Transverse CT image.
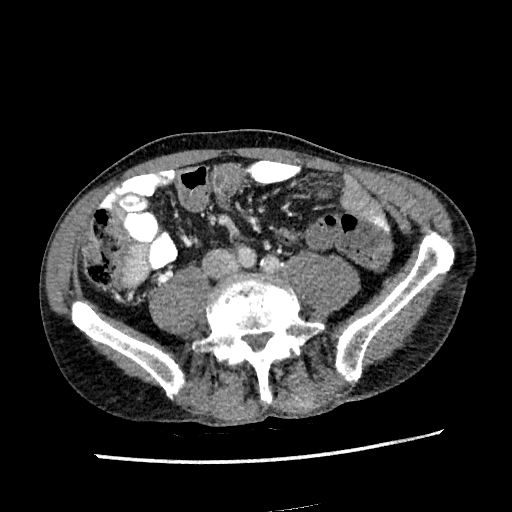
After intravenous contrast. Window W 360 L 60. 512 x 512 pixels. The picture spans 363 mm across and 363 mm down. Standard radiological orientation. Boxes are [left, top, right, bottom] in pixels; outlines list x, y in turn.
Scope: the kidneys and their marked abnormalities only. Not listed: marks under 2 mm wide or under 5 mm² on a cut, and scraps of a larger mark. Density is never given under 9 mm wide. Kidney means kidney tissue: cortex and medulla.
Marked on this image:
This slice is less than 3 cm below the level of the kidneys and shows no kidney.